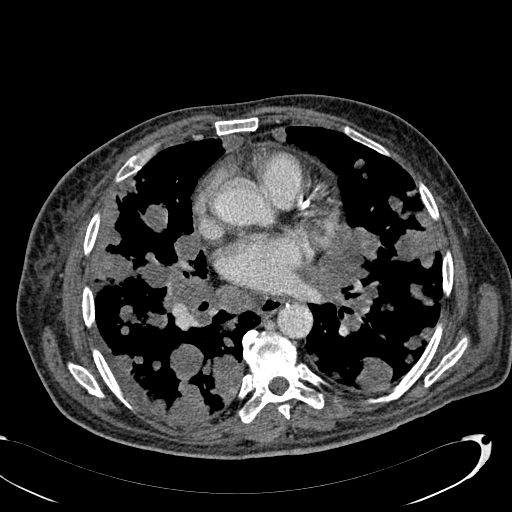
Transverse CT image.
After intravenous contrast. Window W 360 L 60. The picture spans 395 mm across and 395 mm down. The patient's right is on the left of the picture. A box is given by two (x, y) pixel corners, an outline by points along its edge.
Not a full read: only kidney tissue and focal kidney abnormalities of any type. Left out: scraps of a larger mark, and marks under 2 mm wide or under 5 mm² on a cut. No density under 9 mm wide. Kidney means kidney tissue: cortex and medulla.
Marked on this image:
The slice lies above the level of the kidneys, by about 11 cm; no kidney tissue is cut.